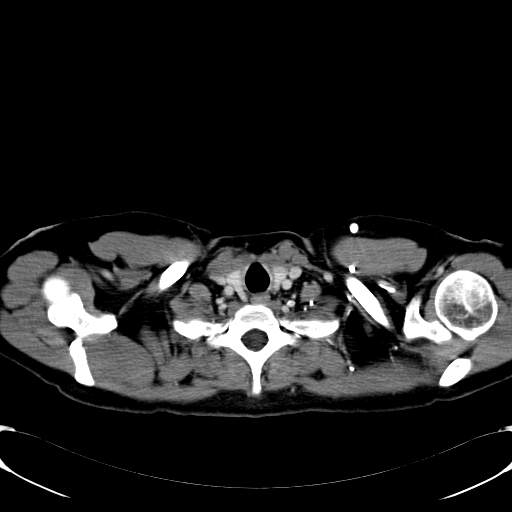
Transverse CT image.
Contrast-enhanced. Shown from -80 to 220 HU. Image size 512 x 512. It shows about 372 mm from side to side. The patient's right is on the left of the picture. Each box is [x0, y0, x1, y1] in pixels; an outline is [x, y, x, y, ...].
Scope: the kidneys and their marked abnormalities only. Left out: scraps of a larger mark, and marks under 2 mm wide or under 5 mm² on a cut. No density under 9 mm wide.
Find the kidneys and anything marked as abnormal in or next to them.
No kidney is on this slice, which lies roughly 22 cm above the level of the kidneys.